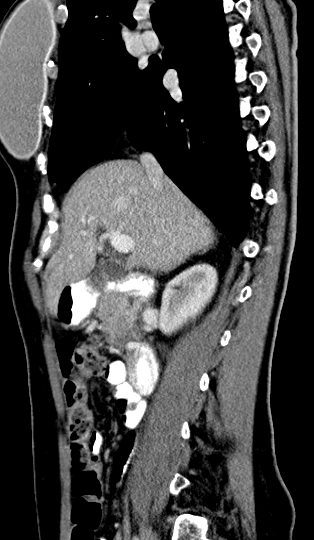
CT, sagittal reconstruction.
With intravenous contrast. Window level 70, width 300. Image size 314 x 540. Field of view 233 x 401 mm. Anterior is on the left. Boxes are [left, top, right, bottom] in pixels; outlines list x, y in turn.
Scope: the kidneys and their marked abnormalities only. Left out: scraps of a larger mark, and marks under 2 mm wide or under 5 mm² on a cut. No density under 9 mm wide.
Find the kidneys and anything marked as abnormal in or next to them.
The right renal parenchyma is at [157, 261, 219, 335].
No lesion is recorded in the right kidney on this cut.